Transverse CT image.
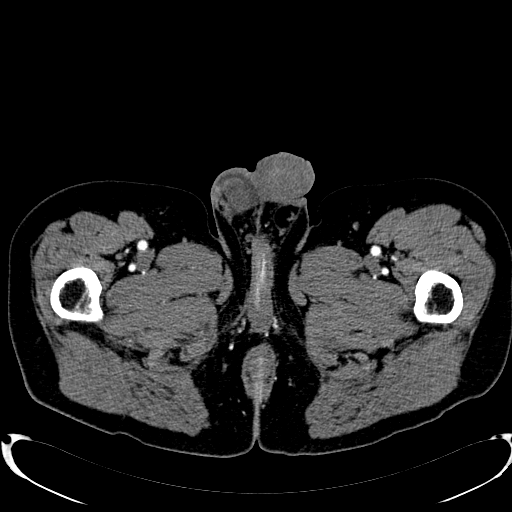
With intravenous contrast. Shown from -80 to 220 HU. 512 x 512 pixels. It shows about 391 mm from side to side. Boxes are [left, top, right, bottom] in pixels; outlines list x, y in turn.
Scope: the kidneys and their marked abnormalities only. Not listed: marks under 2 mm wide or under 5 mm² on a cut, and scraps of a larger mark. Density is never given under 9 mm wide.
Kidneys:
No kidney is on this slice, which lies about 24 cm below the level of the kidney.